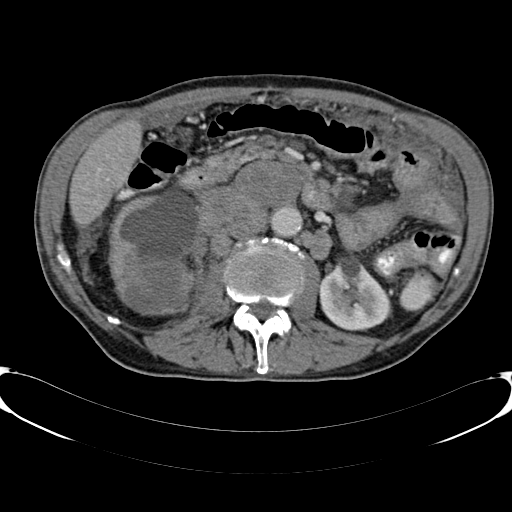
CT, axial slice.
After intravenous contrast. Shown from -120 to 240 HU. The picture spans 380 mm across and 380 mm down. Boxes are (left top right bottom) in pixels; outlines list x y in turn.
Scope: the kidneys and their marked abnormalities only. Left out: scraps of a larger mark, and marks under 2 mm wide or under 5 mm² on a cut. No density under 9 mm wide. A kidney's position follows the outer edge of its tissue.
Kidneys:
Right kidney tissue: in two parts, outline (142 196 152 196 151 206 146 211 142 212 139 216 129 218 120 229 119 234 125 240 128 241 128 243 138 253 150 255 155 259 151 260 156 263 147 268 140 285 130 286 126 289 125 292 128 301 126 302 119 295 112 275 110 262 112 225 117 213 122 206) and outline (178 263 185 265 188 270 193 273 193 279 188 297 186 298 180 310 172 314 160 315 161 311 166 310 181 301 184 296 184 286 183 285 184 273). Left kidney tissue: outline (340 263 342 271 348 277 355 276 359 272 361 264 365 269 384 289 390 301 390 313 388 318 384 322 367 330 346 330 336 326 326 316 321 305 320 289 323 279), cut through its lower pole.
The right kidney has a focal lesion of 47 x 35 mm, posteromedial part, outline (165 261 172 261 177 263 184 272 184 297 182 301 171 308 162 311 159 314 145 313 136 310 130 305 127 300 125 293 126 288 129 286 139 285 144 275 144 272 148 266 154 263 161 263); mean about 30 HU.
Focal lesion of the left kidney, anterior part, 18 x 15 mm, at (337 255 361 278); average density 5 HU, near water density, lower than the kidney tissue beside it (about 115 HU).